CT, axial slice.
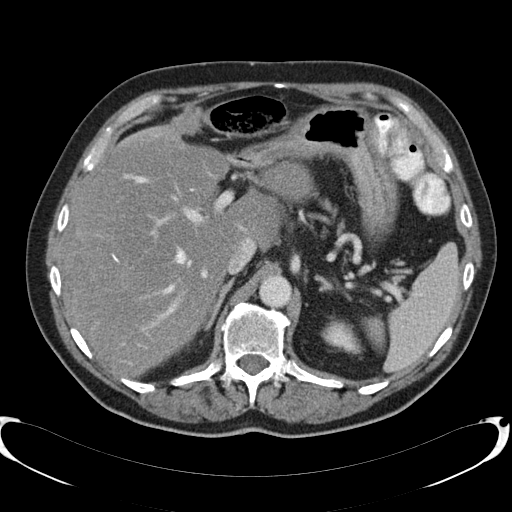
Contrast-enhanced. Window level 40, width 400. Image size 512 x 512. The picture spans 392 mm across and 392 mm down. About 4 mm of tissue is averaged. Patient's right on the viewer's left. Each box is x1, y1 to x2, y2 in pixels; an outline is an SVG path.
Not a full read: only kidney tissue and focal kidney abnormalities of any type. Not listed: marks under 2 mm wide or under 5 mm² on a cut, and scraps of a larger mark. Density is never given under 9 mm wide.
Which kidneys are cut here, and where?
The right kidney is not seen on this cut. Left kidney tissue: outline M332 321H341L342 323H345L351 327L354 335L357 337V339L359 341L360 346L362 347L360 350V353L357 354L350 353L349 351L341 349L340 347L329 345L324 340L323 330Z; the slice crosses its upper pole.
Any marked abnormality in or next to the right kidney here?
No.
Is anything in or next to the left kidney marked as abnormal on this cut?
No. The left kidney shows no marked focal lesion here.